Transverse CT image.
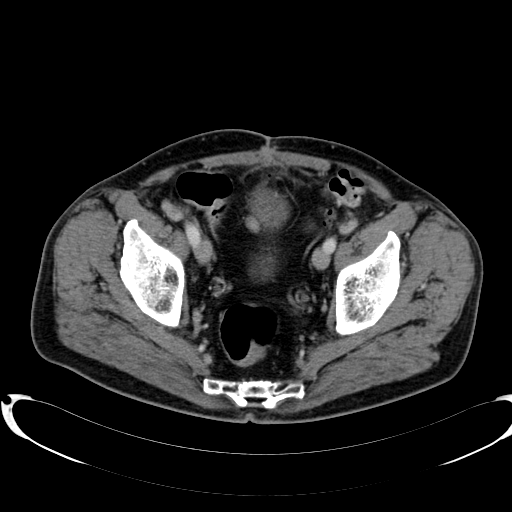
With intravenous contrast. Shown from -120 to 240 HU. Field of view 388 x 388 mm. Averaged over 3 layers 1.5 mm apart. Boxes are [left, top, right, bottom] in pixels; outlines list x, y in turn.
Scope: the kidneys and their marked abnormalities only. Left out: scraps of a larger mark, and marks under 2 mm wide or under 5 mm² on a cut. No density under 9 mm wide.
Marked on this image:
This slice is about 12 cm below the level of the kidneys and shows no kidney.